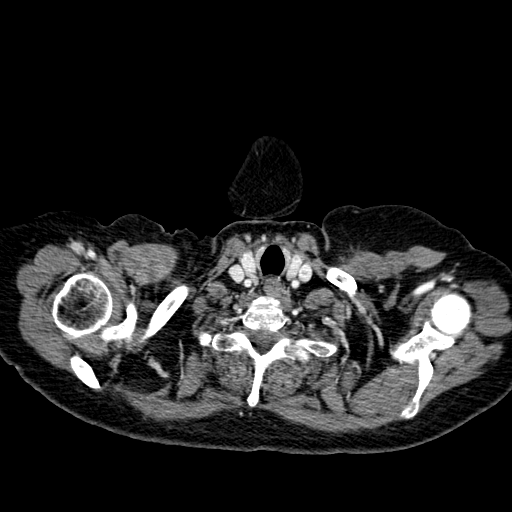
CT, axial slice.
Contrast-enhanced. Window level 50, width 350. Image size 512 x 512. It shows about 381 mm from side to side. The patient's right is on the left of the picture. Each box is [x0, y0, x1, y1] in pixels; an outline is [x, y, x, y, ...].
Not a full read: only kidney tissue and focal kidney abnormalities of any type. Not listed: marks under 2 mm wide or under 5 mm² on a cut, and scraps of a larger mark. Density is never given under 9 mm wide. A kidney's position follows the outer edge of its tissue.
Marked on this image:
The slice lies above the level of the kidneys, by about 21 cm; no kidney tissue is cut.